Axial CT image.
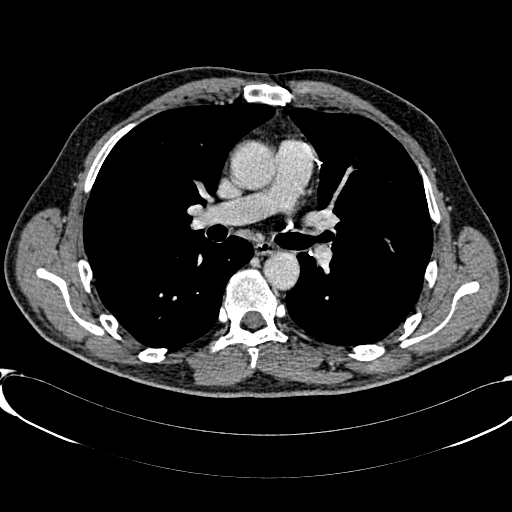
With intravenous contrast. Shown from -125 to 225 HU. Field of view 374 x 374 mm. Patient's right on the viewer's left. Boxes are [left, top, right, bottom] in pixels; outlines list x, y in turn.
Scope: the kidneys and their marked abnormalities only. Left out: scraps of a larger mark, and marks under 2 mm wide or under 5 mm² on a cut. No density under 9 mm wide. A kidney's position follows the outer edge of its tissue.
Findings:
The slice lies above the level of the kidneys, by about 14 cm; no kidney tissue is cut.